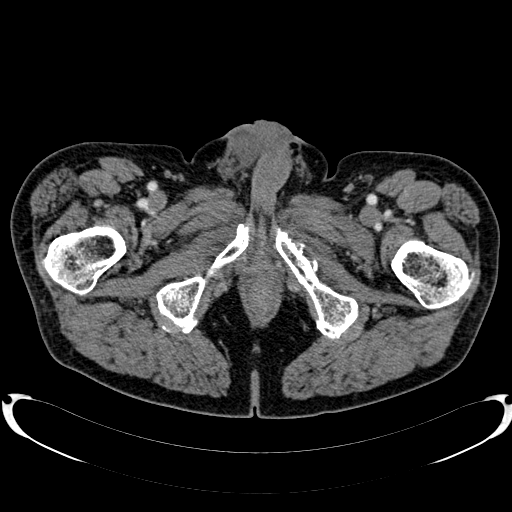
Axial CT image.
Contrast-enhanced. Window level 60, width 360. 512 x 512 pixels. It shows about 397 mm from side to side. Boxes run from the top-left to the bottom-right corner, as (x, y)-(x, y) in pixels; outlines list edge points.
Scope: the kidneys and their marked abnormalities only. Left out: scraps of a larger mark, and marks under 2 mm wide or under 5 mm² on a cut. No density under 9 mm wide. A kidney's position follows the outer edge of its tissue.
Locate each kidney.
The slice lies below the level of the kidneys, by about 21 cm; no kidney tissue is cut.
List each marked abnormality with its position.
None.